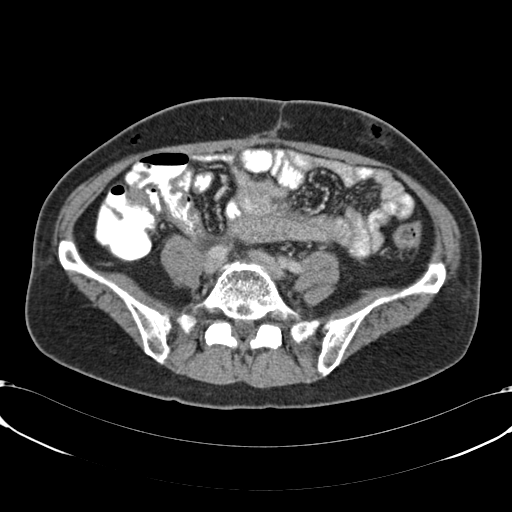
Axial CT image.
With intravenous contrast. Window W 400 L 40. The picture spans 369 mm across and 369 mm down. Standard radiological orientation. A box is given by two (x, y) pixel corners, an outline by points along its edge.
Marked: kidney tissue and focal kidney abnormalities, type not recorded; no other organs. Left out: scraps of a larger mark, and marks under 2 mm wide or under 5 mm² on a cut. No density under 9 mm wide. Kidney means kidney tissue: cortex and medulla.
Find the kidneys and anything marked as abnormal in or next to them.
This slice is about 5 cm below the level of the kidneys and shows no kidney.